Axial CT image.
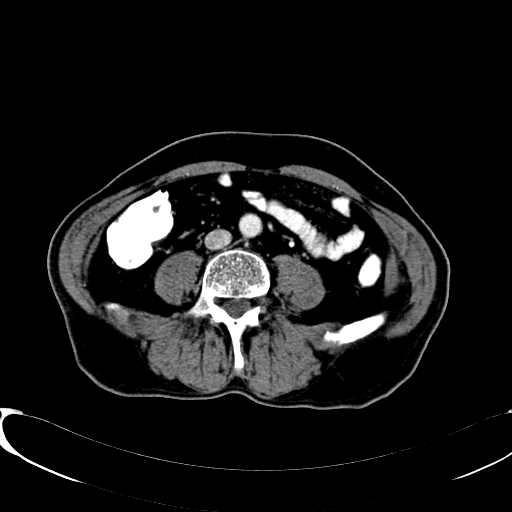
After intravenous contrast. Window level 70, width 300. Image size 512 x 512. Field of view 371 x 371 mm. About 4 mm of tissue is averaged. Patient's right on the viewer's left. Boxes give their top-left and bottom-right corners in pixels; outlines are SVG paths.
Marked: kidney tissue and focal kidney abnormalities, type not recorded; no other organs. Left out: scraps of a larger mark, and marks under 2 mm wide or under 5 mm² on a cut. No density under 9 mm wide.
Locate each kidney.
No kidney is on this slice, which lies roughly 3 cm below the level of the kidneys.
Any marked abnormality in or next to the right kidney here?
No.
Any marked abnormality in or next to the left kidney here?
No.